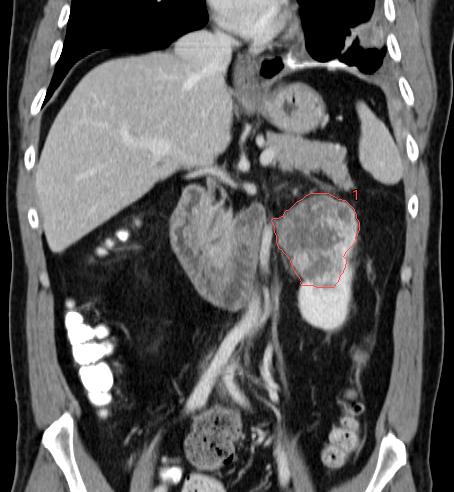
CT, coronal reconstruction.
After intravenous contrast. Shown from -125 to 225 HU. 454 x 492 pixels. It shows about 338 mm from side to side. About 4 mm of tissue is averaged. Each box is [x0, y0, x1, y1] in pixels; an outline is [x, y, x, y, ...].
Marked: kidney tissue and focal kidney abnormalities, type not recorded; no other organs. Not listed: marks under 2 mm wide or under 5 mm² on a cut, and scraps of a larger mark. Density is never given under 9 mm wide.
The right kidney is not seen on this cut. Left kidney tissue: outline [354, 243, 355, 248, 352, 256, 349, 259, 351, 295, 350, 302, 347, 308, 348, 316, 336, 329, 323, 329, 313, 326, 301, 314, 300, 311, 300, 285, 315, 284, 317, 286, 332, 286, 337, 281, 344, 267, 345, 260, 342, 258, 342, 255, 345, 250].
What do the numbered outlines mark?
1. Lesion of the left kidney, medial part, 70 mm, mean about 65 HU, hypodense to the adjacent parenchyma (150 HU).